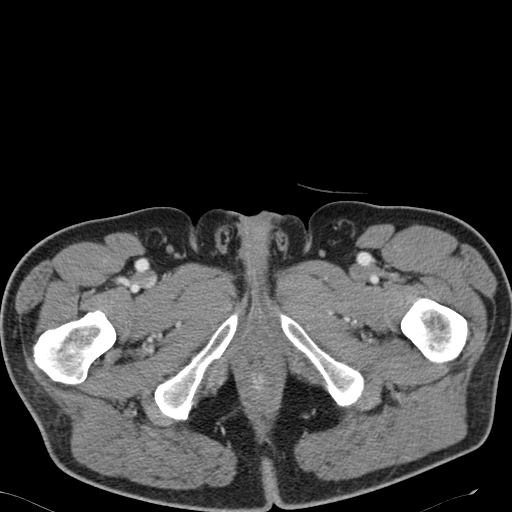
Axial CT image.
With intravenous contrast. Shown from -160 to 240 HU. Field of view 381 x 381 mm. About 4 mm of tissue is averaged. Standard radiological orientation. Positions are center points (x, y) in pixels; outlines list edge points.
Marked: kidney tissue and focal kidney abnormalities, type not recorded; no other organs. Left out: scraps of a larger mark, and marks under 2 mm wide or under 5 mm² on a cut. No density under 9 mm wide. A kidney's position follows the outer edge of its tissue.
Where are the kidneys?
No kidney is on this slice, which lies roughly 25 cm below the level of the kidneys.
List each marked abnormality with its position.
None.